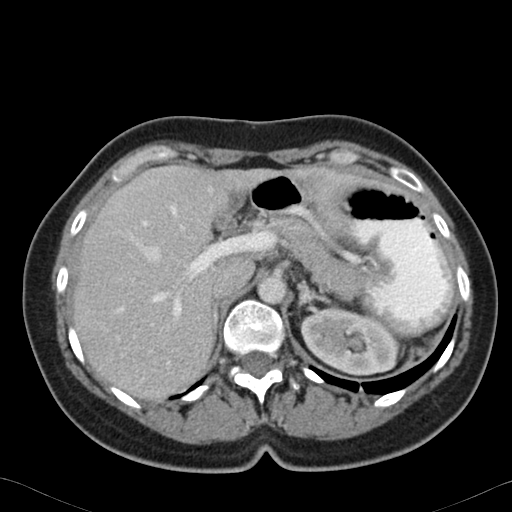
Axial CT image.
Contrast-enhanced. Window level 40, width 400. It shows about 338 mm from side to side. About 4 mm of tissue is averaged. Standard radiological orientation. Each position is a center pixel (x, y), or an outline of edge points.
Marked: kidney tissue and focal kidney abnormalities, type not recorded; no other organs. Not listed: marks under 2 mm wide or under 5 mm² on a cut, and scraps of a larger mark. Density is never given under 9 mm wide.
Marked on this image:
The right kidney is not seen on this cut. Left kidney tissue: outline (332, 309) (347, 310) (356, 313) (359, 316) (362, 316) (367, 319) (372, 319) (382, 326) (392, 336) (397, 345) (398, 357) (395, 365) (386, 372) (377, 372) (375, 374) (370, 375) (354, 375) (330, 366) (315, 356) (310, 351) (301, 334) (302, 323) (308, 316) (315, 312); the slice crosses its upper pole.
The left kidney shows no marked abnormality here.